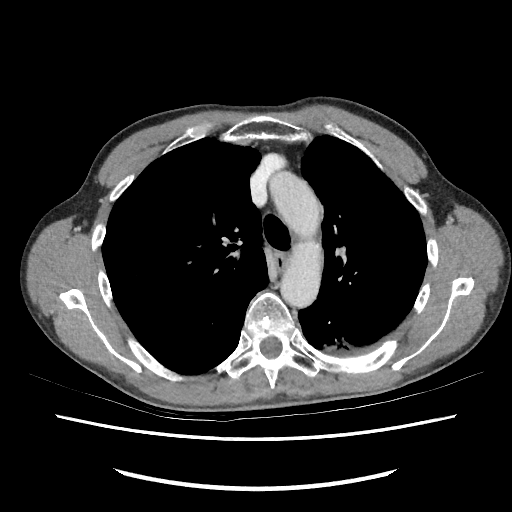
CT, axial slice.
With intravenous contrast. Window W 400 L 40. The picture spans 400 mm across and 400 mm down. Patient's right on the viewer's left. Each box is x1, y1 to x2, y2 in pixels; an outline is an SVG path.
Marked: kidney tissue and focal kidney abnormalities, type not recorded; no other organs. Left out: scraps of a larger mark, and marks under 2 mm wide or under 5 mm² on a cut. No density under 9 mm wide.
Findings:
This slice is about 19 cm above the level of the kidneys and shows no kidney.